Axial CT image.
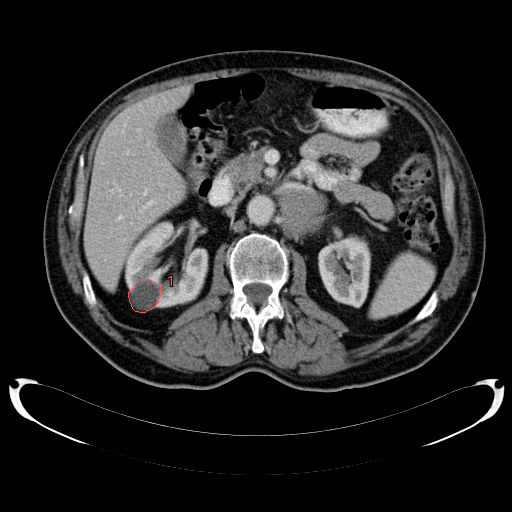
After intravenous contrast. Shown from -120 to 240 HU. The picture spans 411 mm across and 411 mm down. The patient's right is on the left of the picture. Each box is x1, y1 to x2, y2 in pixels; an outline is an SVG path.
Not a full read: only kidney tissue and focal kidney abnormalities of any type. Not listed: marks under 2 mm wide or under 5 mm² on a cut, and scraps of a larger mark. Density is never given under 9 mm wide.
Right kidney tissue: outline M164 222H169L173 225V232L168 246L158 254L156 259V263L159 268H161L165 264L168 265V272L164 278L168 281L171 278L175 279L180 275L184 269V264L187 255L195 248H203L207 251L208 266L203 285L195 299L178 306L157 307V309H154L153 306L157 302V299L160 294L159 290L161 289L149 281H143L139 283L132 292H129L127 286L126 267L133 249L142 237L152 227Z. Left kidney x1=317 y1=236 x2=373 y2=310.
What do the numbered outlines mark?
1. Focal lesion of the right kidney, posterolateral part, 27 by 22 mm, about 10 HU inside, near water density.